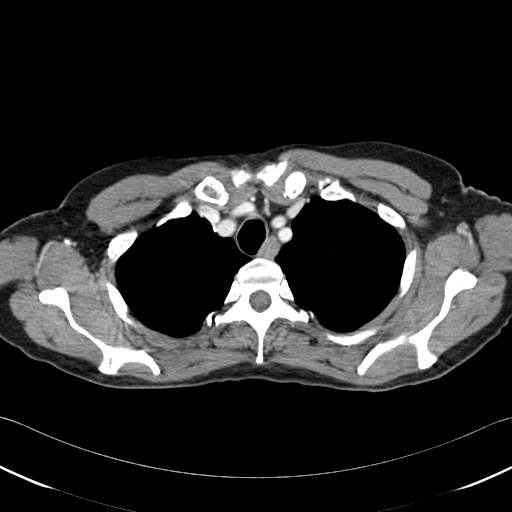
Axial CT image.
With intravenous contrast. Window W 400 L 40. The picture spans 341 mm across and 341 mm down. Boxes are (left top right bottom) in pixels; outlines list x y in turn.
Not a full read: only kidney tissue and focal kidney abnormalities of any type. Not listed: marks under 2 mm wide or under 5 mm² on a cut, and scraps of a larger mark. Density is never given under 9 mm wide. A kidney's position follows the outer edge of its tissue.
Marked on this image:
No kidney is on this slice, which lies roughly 20 cm above the level of the kidneys.